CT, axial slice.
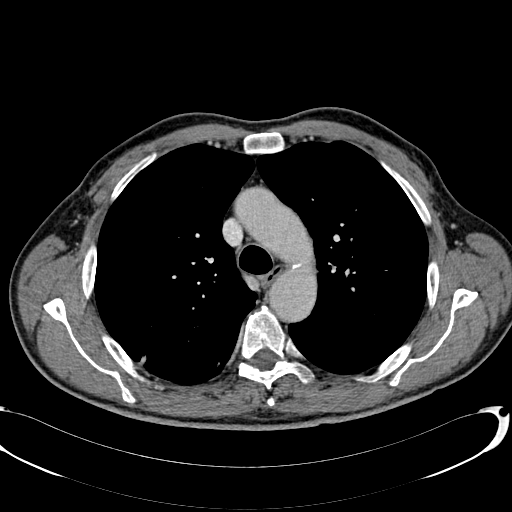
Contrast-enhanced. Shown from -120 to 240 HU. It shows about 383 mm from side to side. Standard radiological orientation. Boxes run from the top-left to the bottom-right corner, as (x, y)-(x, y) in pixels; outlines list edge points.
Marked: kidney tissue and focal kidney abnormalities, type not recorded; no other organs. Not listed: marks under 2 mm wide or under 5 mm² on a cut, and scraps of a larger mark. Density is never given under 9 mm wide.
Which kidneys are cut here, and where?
The slice lies above the level of the kidneys, by roughly 22 cm; no kidney tissue is cut.
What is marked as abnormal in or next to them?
None.